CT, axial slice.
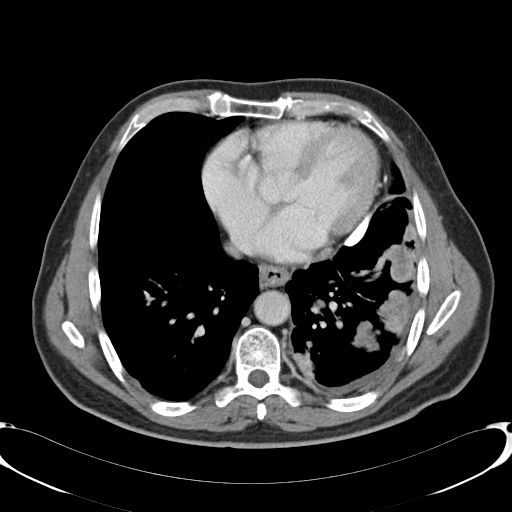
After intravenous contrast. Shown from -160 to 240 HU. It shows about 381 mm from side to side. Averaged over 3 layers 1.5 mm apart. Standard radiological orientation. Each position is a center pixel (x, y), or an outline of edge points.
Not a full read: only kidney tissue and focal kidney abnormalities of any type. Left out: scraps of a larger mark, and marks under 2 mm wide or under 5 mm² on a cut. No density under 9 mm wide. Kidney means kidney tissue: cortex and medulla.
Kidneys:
The slice lies above the level of the kidneys, by roughly 11 cm; no kidney tissue is cut.